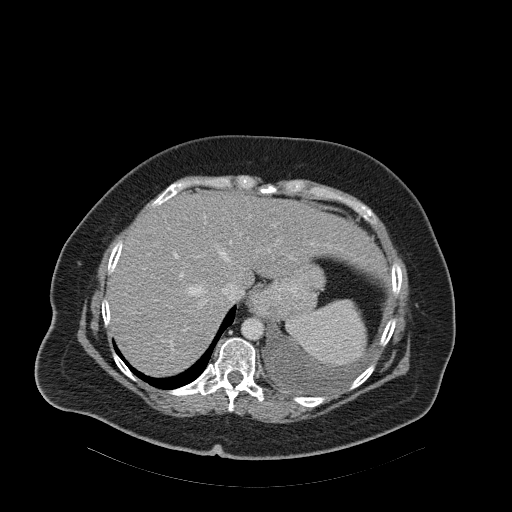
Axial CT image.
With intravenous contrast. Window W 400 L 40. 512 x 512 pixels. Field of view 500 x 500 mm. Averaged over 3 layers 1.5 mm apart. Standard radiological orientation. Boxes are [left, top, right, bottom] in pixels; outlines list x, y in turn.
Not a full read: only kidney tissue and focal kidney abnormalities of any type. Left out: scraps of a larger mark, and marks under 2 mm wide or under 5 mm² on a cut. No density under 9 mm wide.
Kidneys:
This slice is roughly 5 cm above the level of the kidneys and shows no kidney.